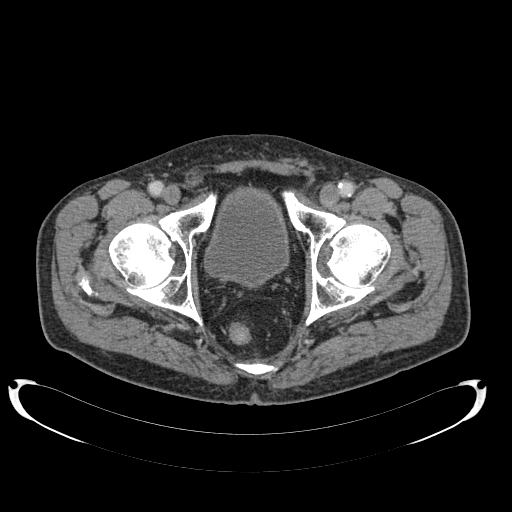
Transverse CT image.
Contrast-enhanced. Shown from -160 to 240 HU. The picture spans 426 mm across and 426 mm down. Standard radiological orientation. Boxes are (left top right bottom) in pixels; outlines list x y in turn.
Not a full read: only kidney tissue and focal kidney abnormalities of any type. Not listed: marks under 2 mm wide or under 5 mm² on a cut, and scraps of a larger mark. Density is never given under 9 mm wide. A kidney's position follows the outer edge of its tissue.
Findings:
No kidney is on this slice, which lies about 16 cm below the level of the kidneys.